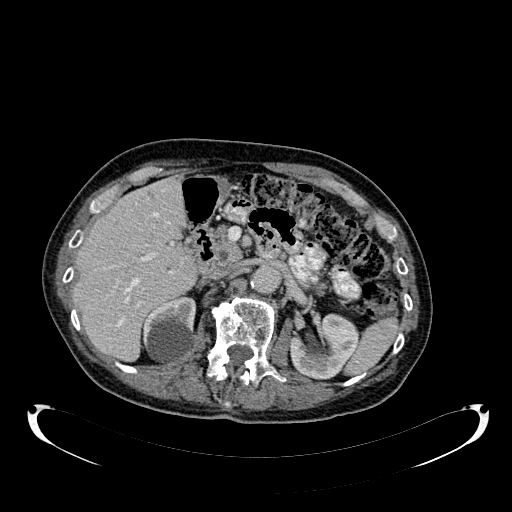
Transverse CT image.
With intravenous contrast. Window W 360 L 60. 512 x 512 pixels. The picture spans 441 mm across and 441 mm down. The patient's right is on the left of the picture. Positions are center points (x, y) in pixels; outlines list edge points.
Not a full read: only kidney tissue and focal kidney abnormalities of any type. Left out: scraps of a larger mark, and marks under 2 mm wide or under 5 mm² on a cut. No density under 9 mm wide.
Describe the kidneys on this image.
Right kidney tissue: outline (180, 298) (187, 298) (193, 300) (196, 305) (192, 330) (186, 326) (184, 322) (168, 317) (164, 320) (158, 321) (151, 325) (152, 328) (147, 338) (147, 345) (144, 346) (144, 328) (147, 316) (156, 307) (161, 305) (164, 302) (168, 300) (175, 300), at the level of its upper pole. Left kidney tissue: outline (327, 315) (338, 315) (349, 320) (358, 331) (359, 340) (352, 355) (345, 361) (344, 366) (337, 375) (325, 380) (315, 380) (314, 378) (304, 376) (297, 372) (293, 365) (293, 362) (291, 361) (289, 346) (291, 339) (298, 337) (301, 339) (302, 347) (304, 350) (310, 354) (325, 354) (328, 352) (329, 345) (322, 336) (322, 322) (323, 318).
The right kidney has an abnormality of 43 mm, posterior part, outline (167, 317) (185, 322) (186, 325) (195, 335) (195, 345) (188, 354) (174, 359) (168, 363) (162, 363) (153, 360) (147, 351) (146, 346) (147, 337) (152, 327) (151, 324) (163, 320); about 10 HU inside, near water density, lower than the kidney tissue beside it (about 100 HU).
No focal abnormality is marked in the left kidney on this image.